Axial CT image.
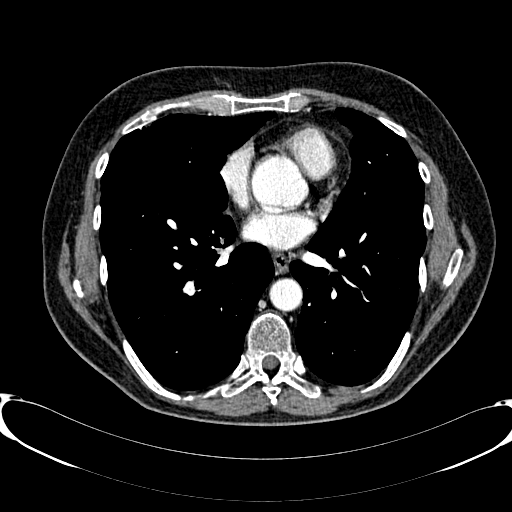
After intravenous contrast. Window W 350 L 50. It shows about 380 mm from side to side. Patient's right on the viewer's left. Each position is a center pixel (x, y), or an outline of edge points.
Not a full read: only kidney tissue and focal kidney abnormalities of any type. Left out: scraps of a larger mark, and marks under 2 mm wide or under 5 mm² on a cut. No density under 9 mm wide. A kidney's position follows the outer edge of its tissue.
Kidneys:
This slice is about 14 cm above the level of the kidneys and shows no kidney.